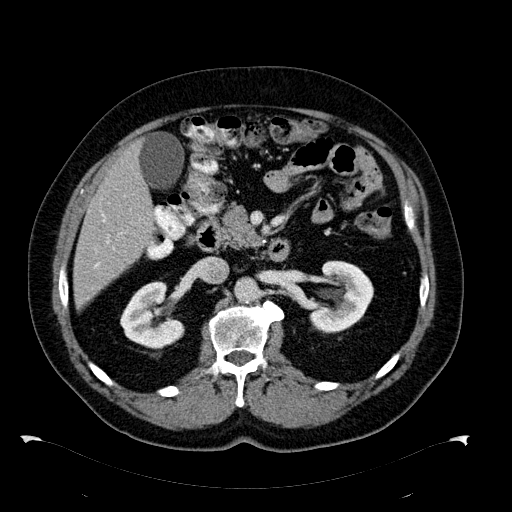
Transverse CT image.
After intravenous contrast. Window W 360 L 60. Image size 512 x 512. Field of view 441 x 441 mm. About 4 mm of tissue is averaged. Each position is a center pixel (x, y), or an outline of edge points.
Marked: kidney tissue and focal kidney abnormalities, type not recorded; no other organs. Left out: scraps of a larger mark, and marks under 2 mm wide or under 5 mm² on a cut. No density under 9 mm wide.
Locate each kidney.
Right kidney tissue: outline (152, 282) (163, 282) (166, 286) (166, 291) (164, 300) (160, 303) (155, 303) (151, 306) (149, 309) (152, 313) (152, 325) (158, 326) (166, 322) (167, 320) (176, 320) (183, 327) (182, 336) (178, 340) (173, 342) (171, 345) (167, 345) (161, 348) (153, 348) (140, 345) (137, 342) (129, 339) (125, 336) (121, 324) (123, 312) (127, 308) (131, 298) (139, 289) (144, 287) (146, 284), at the level of its mid portion. Left kidney tissue: outline (327, 261) (344, 261) (348, 264) (352, 264) (359, 267) (363, 273) (368, 277) (373, 286) (372, 300) (370, 301) (363, 316) (358, 322) (352, 326) (338, 332) (325, 332) (319, 330) (313, 325) (311, 320) (311, 313) (316, 309) (322, 307) (336, 309) (344, 299) (346, 292) (345, 284) (339, 281) (336, 276) (326, 276) (324, 274) (323, 266), cut through its mid portion.
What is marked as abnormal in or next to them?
The right kidney shows no marked focal lesion here.